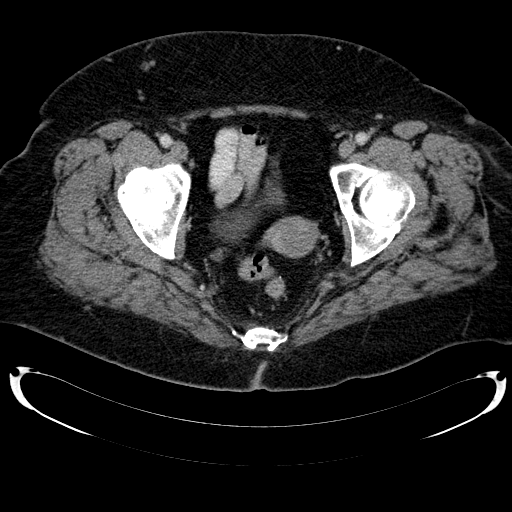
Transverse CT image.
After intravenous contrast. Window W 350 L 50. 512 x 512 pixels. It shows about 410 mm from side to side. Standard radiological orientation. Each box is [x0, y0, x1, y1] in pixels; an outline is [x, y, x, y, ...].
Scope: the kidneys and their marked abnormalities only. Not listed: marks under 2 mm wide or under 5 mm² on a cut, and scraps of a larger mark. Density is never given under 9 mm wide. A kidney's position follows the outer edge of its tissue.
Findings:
This slice is about 14 cm below the level of the kidney and shows no kidney.